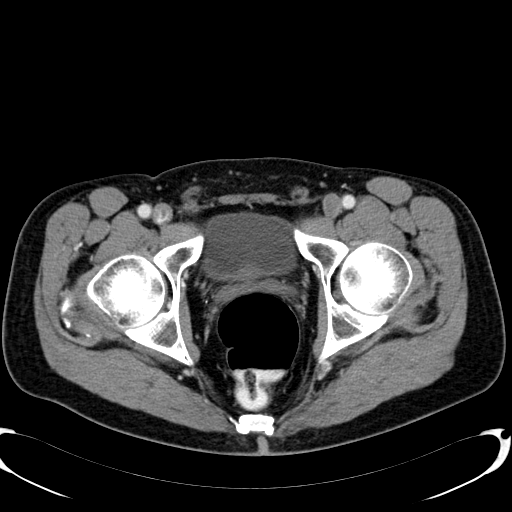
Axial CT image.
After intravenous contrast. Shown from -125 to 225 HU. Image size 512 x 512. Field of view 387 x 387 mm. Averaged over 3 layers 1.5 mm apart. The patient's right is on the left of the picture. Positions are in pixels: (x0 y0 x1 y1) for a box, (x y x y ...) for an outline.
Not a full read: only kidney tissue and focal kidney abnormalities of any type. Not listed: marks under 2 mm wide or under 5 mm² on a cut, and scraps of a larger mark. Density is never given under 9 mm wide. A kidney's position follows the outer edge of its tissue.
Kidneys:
This slice is roughly 22 cm below the level of the kidney and shows no kidney.